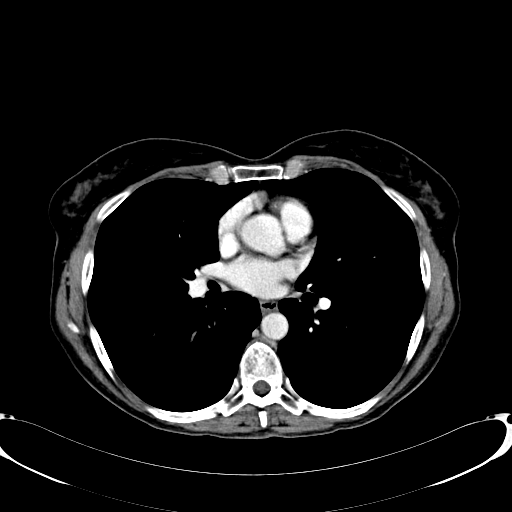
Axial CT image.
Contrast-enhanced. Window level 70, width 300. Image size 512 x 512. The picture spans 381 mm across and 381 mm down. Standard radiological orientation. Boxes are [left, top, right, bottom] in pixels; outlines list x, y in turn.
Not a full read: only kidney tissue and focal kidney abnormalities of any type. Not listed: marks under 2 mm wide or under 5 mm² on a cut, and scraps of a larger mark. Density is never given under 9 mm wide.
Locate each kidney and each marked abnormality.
This slice is roughly 12 cm above the level of the kidneys and shows no kidney.